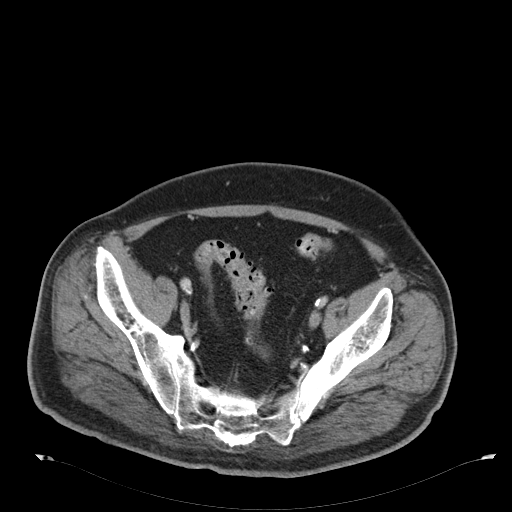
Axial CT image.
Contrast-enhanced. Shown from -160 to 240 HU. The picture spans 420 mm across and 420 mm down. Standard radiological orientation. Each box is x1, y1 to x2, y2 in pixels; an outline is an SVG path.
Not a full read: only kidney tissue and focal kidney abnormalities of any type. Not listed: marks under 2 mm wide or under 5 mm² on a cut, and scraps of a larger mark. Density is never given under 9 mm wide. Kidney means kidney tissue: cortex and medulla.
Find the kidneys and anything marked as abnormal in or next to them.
The slice lies below the level of the kidneys, by roughly 13 cm; no kidney tissue is cut.